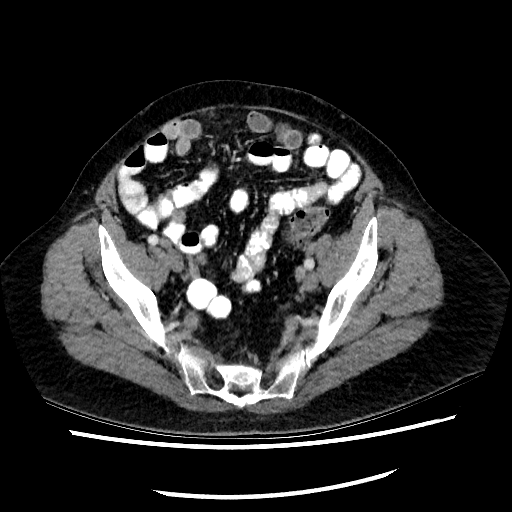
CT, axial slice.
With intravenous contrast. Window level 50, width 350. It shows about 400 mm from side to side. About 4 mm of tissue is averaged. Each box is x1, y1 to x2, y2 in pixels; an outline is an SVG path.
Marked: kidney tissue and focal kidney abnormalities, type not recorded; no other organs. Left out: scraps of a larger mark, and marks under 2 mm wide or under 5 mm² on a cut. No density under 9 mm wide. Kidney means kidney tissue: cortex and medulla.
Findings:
No kidney is on this slice, which lies about 8 cm below the level of the kidneys.